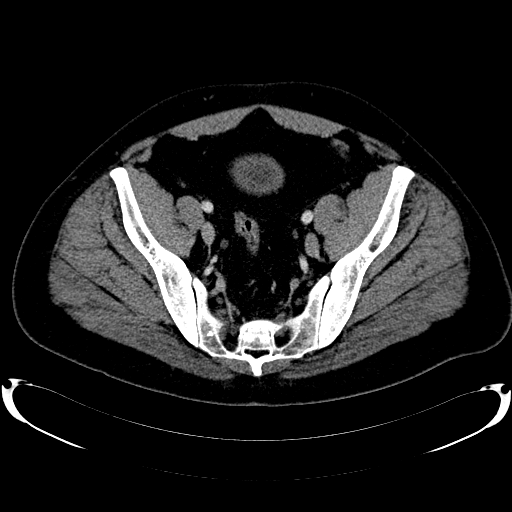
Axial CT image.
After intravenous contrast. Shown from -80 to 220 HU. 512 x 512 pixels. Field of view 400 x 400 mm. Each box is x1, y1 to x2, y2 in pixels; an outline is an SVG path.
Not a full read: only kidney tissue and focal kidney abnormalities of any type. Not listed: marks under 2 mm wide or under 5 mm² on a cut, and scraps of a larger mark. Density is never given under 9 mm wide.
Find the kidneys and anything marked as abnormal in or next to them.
No kidney is on this slice, which lies about 12 cm below the level of the kidneys.